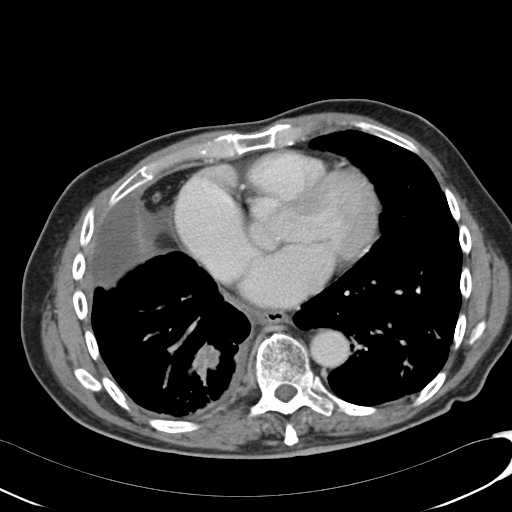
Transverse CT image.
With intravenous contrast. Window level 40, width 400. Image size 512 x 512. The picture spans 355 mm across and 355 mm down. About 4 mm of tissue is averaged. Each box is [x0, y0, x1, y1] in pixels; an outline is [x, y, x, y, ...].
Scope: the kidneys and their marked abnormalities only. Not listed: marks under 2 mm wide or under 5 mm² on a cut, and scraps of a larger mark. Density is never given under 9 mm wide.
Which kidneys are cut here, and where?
The slice lies above the level of the kidneys, by roughly 8 cm; no kidney tissue is cut.
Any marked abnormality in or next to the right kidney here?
No.
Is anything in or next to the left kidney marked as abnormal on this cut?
No.